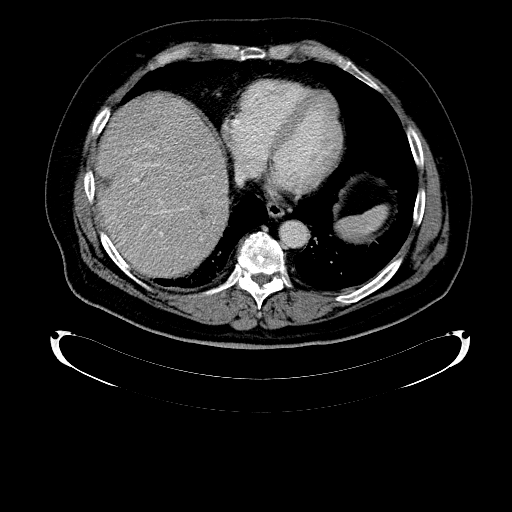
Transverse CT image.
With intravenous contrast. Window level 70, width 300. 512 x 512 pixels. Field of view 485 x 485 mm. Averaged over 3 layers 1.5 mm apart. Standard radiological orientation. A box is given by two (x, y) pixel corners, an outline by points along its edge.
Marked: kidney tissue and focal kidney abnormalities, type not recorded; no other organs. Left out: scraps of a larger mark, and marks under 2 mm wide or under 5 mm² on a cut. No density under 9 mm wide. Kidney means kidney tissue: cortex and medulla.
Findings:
This slice is roughly 8 cm above the level of the kidneys and shows no kidney.